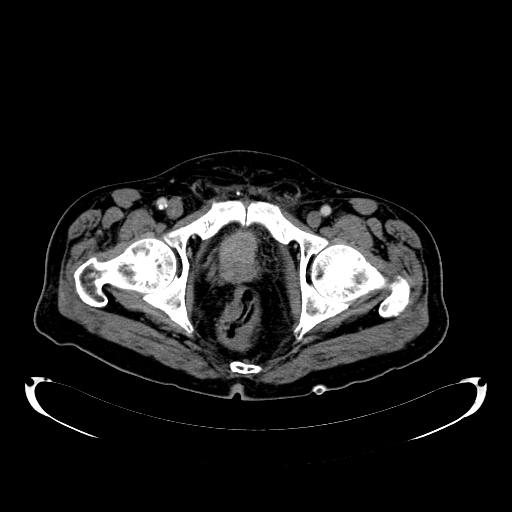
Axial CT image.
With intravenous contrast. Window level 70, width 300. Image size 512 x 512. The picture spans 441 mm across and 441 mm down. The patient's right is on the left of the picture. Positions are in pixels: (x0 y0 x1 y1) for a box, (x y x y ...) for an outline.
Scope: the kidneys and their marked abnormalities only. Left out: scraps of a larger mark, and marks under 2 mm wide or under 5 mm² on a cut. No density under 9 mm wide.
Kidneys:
The slice lies below the level of the kidneys, by roughly 12 cm; no kidney tissue is cut.